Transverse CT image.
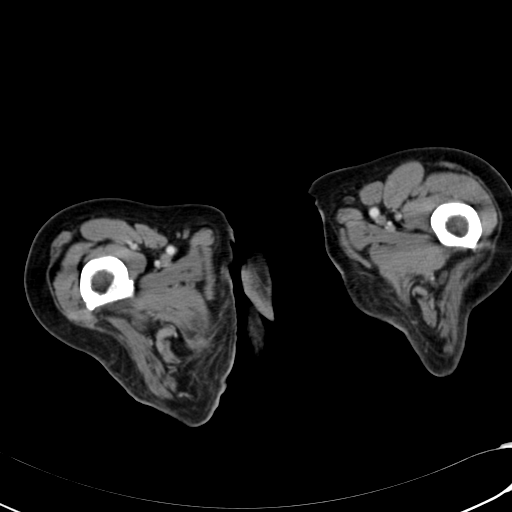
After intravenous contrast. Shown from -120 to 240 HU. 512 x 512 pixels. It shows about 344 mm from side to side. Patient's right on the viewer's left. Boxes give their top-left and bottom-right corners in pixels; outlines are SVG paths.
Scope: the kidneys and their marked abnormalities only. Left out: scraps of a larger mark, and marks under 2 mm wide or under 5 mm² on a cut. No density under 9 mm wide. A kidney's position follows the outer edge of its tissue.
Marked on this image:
This slice is roughly 24 cm below the level of the kidneys and shows no kidney.